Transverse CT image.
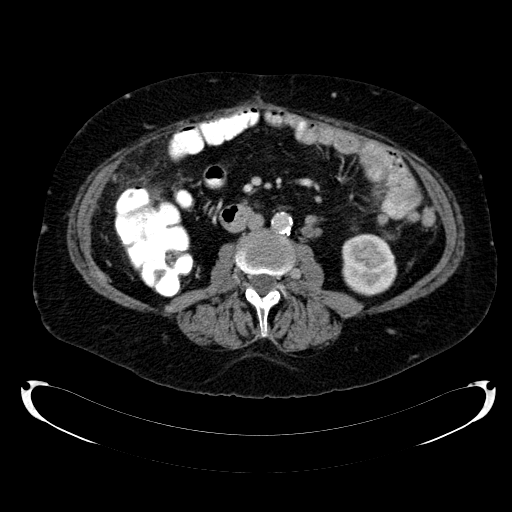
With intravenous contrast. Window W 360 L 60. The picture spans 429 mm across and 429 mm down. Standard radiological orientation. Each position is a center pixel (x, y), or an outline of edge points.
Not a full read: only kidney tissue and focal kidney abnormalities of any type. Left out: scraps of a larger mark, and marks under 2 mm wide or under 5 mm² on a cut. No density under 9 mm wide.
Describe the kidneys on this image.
The right kidney is not seen on this cut. Left kidney tissue: outline (363, 234) (378, 236) (379, 238) (387, 242) (391, 252) (394, 254) (395, 257) (397, 269) (396, 277) (393, 284) (381, 294) (359, 294) (358, 292) (352, 290) (346, 284) (343, 276) (344, 243) (348, 239) (353, 238) (354, 236), at the level of its lower pole.
The left kidney shows no marked focal lesion here.